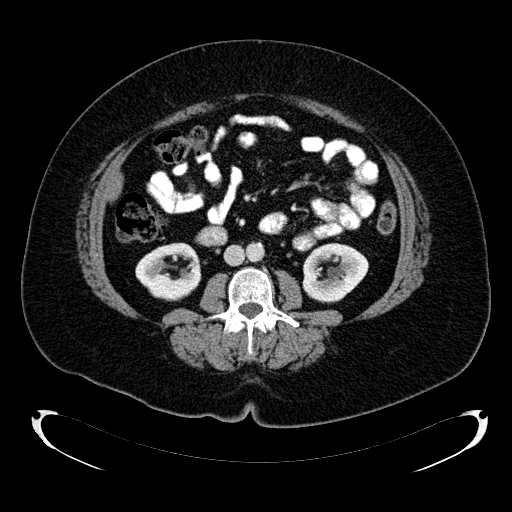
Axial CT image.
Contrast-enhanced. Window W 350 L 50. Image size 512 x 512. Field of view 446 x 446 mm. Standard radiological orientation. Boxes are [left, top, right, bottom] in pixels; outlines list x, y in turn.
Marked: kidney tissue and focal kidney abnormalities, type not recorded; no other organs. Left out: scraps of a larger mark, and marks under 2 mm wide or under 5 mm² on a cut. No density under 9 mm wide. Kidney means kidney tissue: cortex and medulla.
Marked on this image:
Right kidney tissue: [135, 241, 202, 302]. Left kidney [301, 241, 371, 304].
No focal abnormality is marked in either kidney on this image.